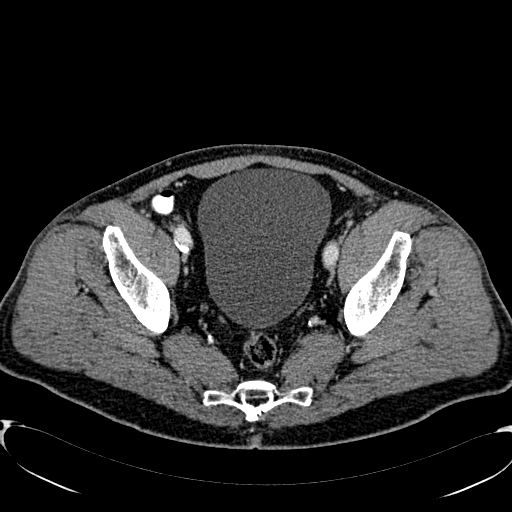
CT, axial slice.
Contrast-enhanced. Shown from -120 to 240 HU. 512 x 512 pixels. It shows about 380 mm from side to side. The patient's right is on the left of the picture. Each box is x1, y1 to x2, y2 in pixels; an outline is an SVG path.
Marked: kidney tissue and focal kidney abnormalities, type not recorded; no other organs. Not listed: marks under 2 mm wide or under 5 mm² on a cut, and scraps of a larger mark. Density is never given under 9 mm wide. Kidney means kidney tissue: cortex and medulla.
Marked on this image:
No kidney is on this slice, which lies about 13 cm below the level of the kidney.